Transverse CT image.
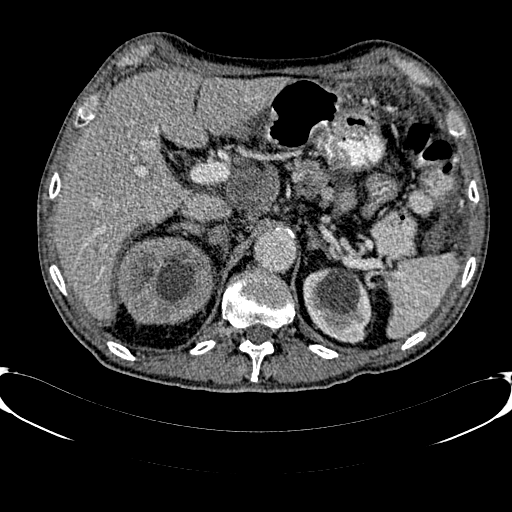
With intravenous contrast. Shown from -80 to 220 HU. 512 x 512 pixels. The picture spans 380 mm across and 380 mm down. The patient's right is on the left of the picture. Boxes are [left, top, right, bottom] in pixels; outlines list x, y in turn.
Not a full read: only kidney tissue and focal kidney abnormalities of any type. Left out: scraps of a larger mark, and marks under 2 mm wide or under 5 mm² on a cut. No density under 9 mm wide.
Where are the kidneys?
Right kidney tissue: outline [146, 237, 153, 237, 159, 240, 177, 241, 182, 244, 186, 243, 200, 250, 212, 263, 211, 293, 202, 310, 192, 319, 174, 324, 143, 323, 129, 311, 122, 300, 118, 287, 116, 285, 116, 272, 124, 256, 131, 246, 137, 241]. Left kidney tissue: outline [325, 267, 333, 268, 320, 280, 315, 292, 315, 298, 320, 308, 336, 312, 342, 315, 346, 315, 353, 311, 358, 306, 360, 300, 360, 289, 353, 274, 360, 278, 369, 294, 372, 317, 367, 326, 365, 337, 363, 341, 359, 343, 345, 343, 334, 339, 321, 332, 309, 317, 304, 303, 304, 283, 311, 273, 320, 268]; the slice crosses its upper pole.
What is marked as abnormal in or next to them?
- Lesion of the left kidney, anterior part, 36 x 34 mm, at [314, 266, 361, 316]; about 5 HU inside, near water density.
No lesion is recorded in the right kidney on this cut.